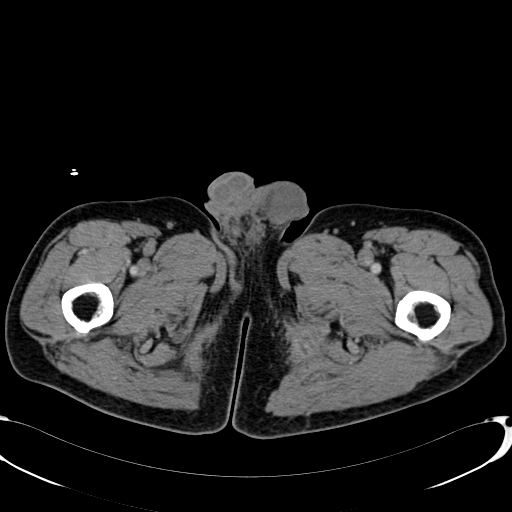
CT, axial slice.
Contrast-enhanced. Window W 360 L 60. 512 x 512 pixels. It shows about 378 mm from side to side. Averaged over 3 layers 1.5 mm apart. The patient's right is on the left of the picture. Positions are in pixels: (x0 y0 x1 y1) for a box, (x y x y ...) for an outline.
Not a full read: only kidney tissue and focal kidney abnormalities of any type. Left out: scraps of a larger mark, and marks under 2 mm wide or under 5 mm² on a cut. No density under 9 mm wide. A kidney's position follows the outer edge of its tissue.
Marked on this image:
No kidney is on this slice, which lies about 23 cm below the level of the kidneys.